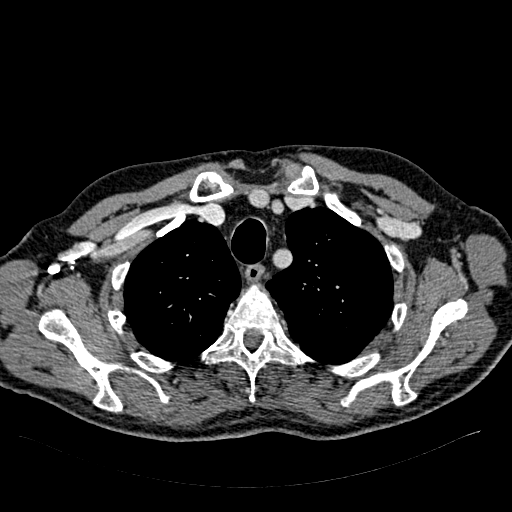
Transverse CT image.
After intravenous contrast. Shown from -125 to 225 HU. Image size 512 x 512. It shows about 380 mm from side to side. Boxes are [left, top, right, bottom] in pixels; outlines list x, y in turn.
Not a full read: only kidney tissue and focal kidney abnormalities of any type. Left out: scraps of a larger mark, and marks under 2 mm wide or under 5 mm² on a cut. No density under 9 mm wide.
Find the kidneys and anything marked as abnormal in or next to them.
This slice is about 23 cm above the level of the kidneys and shows no kidney.